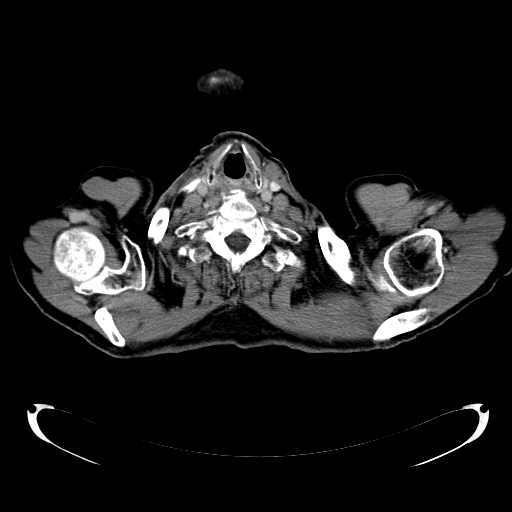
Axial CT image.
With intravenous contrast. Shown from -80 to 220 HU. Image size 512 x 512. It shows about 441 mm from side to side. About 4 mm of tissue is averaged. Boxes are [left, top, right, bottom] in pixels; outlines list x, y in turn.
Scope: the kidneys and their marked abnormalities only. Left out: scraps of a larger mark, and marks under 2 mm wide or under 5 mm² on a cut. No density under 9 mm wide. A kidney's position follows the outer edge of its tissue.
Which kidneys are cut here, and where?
This slice is roughly 27 cm above the level of the kidneys and shows no kidney.
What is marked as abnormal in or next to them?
None.